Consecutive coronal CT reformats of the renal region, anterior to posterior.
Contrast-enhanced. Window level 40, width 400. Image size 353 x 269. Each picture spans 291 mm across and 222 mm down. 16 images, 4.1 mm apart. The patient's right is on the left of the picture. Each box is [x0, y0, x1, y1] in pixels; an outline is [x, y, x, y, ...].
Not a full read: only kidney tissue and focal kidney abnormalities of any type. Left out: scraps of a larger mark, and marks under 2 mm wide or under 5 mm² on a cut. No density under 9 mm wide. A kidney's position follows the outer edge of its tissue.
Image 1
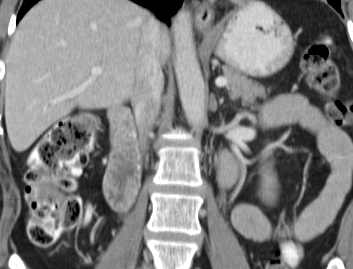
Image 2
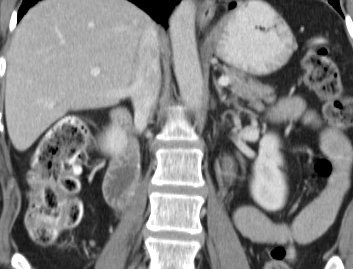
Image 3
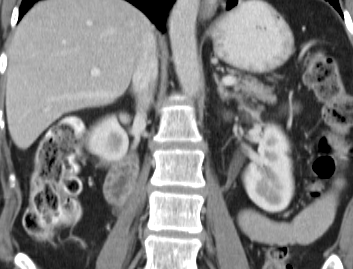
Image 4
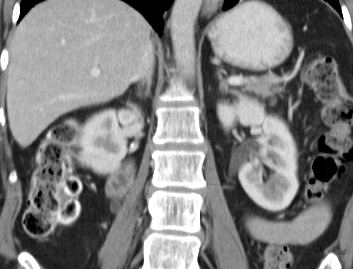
The left kidney comes into view on image 1. Right kidney: first seen on image 2. On image 2, right kidney [97, 125, 128, 157] and left kidney [249, 131, 289, 214]. No lesion is marked on images 1 to 4.
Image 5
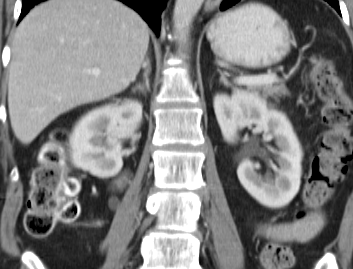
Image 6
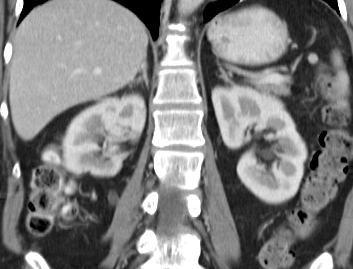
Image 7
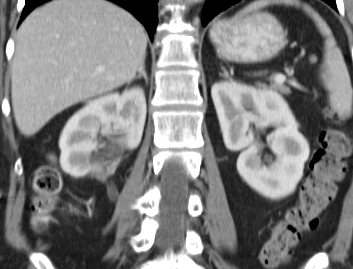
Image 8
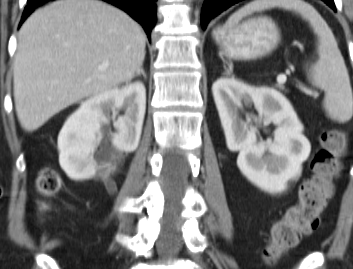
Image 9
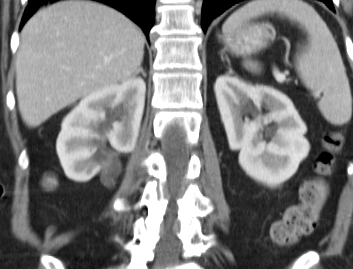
Image 7: right kidney [57, 86, 149, 180] and left kidney [209, 78, 311, 201]. Images 5 to 9: no lesion recorded.
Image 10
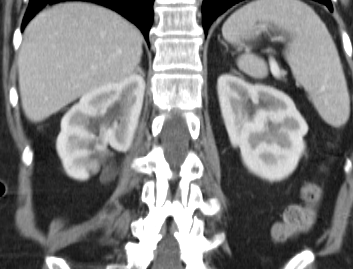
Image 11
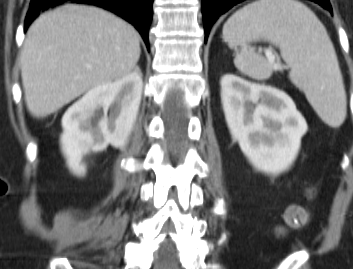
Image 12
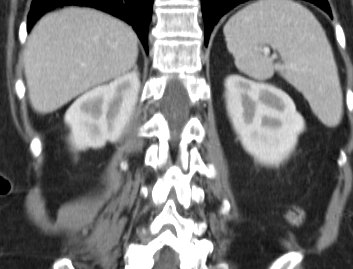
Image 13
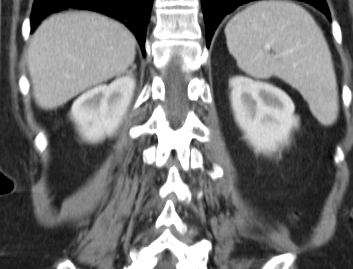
Image 12: right kidney [63, 69, 142, 157] and left kidney [223, 73, 306, 168]. No lesion is marked on images 10 to 13.
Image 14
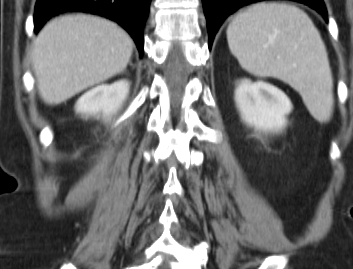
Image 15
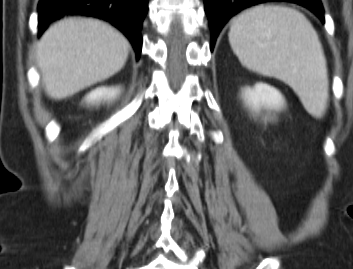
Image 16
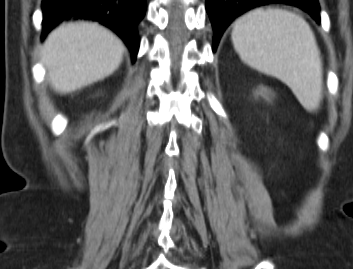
Images 14 to 16: no lesion recorded. The left kidney ends on image 15. The right kidney ends on image 15.
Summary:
The right kidney measures about 10.5 cm from pole to pole (tissue volume about 130 mL), with no marked lesions.
The left kidney measures about 12.5 cm from pole to pole (tissue volume about 180 mL), with no marked lesions.